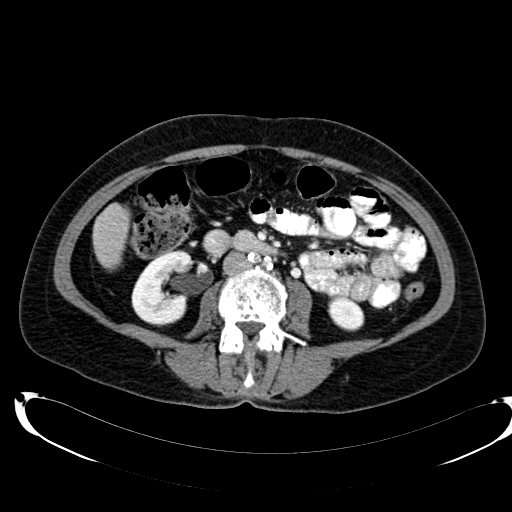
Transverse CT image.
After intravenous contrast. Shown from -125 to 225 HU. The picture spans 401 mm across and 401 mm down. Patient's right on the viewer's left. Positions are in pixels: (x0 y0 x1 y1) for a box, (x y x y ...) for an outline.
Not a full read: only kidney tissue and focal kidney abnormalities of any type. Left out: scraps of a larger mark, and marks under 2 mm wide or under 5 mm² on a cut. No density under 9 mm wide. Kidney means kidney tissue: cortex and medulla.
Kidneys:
The right renal parenchyma is at (130 249 193 325), at the level of its mid portion. Left kidney (327 297 365 331), cut through its lower pole.
No focal abnormality is marked in either kidney on this image.